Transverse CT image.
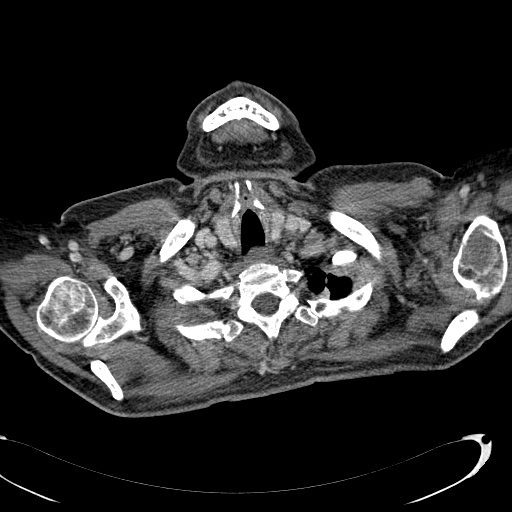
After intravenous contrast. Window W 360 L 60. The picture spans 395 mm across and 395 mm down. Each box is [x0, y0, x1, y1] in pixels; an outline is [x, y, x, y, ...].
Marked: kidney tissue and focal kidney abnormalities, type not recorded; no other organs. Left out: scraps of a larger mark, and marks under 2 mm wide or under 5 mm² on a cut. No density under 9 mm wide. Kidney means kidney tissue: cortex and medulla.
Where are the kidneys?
This slice is about 25 cm above the level of the kidneys and shows no kidney.
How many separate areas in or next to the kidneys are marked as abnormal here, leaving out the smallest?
None.